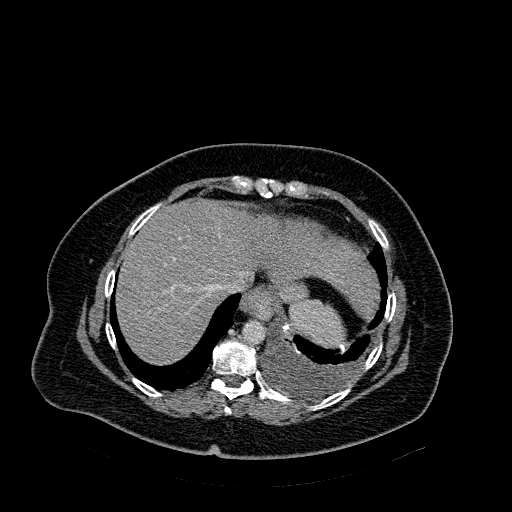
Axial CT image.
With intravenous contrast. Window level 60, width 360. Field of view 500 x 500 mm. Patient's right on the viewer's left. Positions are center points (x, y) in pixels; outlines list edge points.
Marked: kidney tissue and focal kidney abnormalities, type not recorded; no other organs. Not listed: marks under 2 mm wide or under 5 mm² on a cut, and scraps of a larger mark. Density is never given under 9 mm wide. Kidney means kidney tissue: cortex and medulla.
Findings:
No kidney is on this slice, which lies about 6 cm above the level of the kidneys.